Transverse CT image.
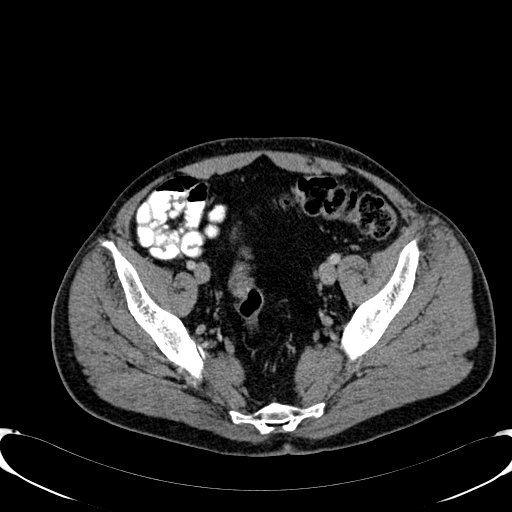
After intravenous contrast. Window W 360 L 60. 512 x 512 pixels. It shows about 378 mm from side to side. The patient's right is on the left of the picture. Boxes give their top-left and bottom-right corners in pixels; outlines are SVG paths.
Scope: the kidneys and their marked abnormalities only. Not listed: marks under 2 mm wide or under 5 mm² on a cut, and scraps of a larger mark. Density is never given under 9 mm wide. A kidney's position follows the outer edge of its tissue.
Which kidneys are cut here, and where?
No kidney is on this slice, which lies about 9 cm below the level of the kidney.
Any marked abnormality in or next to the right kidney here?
No.
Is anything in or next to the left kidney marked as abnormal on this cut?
No.